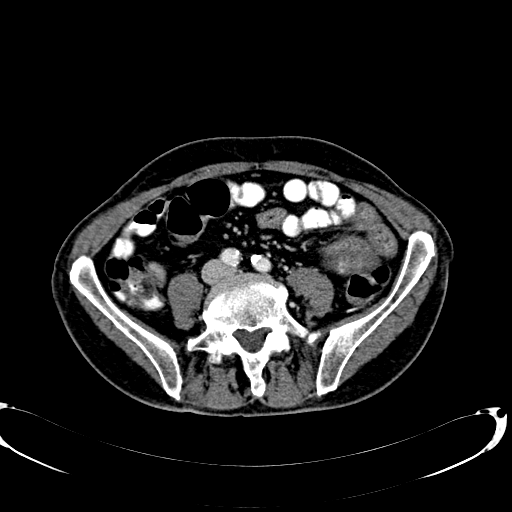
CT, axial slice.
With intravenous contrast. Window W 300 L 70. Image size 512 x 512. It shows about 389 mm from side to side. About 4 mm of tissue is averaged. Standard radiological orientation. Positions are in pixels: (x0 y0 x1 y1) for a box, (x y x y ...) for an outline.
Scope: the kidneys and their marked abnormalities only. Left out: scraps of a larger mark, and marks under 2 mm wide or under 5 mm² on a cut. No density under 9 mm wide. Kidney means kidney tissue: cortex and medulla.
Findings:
No kidney is on this slice, which lies roughly 4 cm below the level of the kidney.